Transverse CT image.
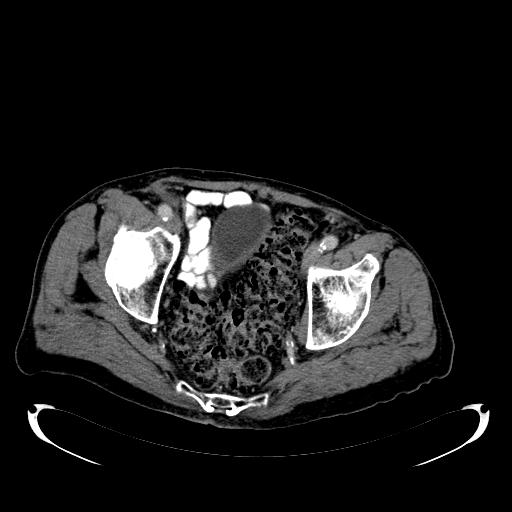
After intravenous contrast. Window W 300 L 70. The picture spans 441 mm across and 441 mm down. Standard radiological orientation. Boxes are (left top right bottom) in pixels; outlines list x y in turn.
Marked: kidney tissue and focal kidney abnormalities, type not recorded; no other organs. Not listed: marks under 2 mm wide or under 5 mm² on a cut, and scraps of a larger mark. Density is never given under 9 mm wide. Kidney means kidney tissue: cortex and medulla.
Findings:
This slice is roughly 10 cm below the level of the kidneys and shows no kidney.